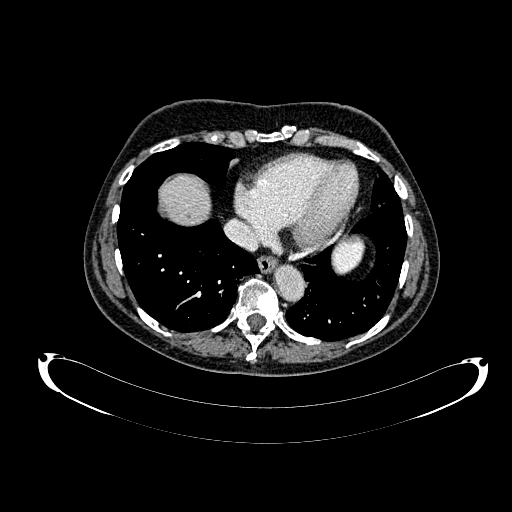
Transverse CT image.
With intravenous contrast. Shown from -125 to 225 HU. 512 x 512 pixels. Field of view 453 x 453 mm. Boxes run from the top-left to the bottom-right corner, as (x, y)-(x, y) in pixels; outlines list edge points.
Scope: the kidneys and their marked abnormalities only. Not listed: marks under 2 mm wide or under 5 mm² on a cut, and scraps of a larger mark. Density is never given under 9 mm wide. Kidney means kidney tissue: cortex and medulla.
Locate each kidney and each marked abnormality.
This slice is about 7 cm above the level of the kidneys and shows no kidney.